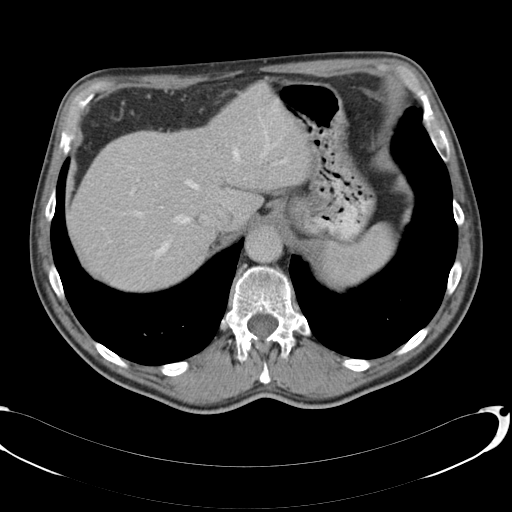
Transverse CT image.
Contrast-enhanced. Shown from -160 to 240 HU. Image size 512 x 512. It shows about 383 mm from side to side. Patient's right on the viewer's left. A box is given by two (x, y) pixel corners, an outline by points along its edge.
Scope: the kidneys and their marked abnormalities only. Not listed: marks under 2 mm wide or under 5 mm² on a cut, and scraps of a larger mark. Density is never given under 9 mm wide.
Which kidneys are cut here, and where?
This slice is about 3 cm above the level of the kidneys and shows no kidney.
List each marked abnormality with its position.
None.